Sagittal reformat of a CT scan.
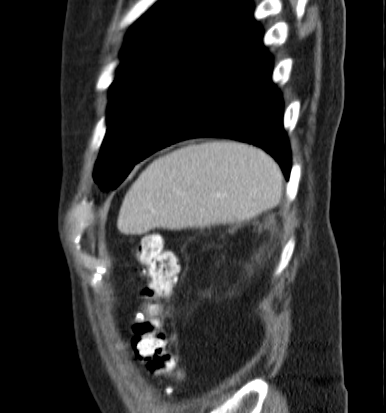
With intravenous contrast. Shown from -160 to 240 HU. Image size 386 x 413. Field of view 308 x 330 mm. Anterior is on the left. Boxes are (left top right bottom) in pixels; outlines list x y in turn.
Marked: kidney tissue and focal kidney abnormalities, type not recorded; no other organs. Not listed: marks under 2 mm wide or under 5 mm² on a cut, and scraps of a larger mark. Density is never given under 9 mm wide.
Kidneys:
The left renal parenchyma is at (249 215 273 227).
Left renal focal lesion, at (262 219 278 234); seen only at its margin on this cut.